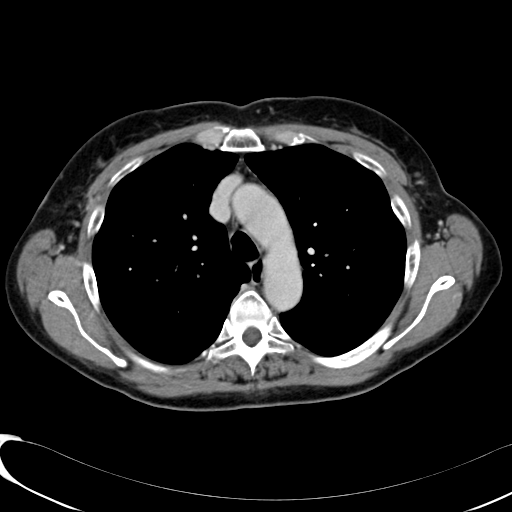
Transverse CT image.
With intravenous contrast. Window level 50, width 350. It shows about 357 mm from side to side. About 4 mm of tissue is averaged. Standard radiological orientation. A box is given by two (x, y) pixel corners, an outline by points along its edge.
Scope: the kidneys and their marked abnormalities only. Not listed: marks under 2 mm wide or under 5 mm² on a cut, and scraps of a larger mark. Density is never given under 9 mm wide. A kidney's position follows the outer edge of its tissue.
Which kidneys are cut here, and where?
This slice is roughly 19 cm above the level of the kidneys and shows no kidney.
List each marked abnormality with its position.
None.